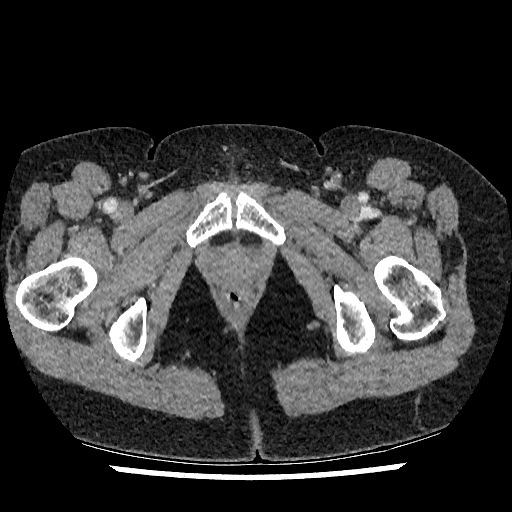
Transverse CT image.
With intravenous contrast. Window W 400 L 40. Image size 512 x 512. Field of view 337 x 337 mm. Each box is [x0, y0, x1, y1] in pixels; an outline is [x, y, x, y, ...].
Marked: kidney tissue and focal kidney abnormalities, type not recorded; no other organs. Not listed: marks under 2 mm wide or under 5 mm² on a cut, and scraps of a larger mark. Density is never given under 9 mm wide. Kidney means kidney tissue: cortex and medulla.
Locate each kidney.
No kidney is on this slice, which lies about 20 cm below the level of the kidneys.
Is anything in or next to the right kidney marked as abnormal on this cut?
No.
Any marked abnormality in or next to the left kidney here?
No.